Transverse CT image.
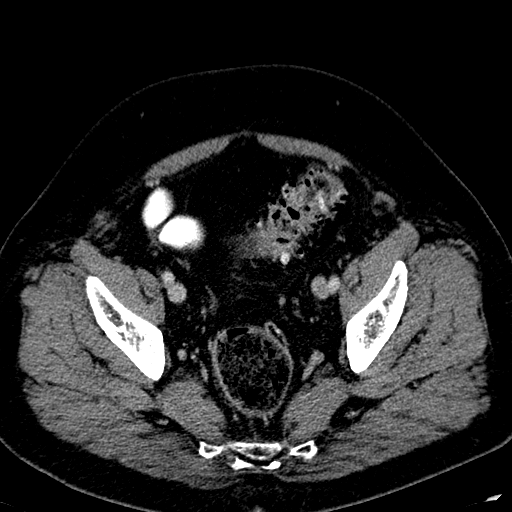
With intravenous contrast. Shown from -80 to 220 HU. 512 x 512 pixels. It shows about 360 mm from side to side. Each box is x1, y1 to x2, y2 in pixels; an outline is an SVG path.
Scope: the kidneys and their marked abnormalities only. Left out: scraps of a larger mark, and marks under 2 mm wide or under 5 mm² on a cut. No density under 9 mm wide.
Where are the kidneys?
This slice is roughly 13 cm below the level of the kidneys and shows no kidney.
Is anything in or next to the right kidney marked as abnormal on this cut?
No.
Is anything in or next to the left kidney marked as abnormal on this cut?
No.